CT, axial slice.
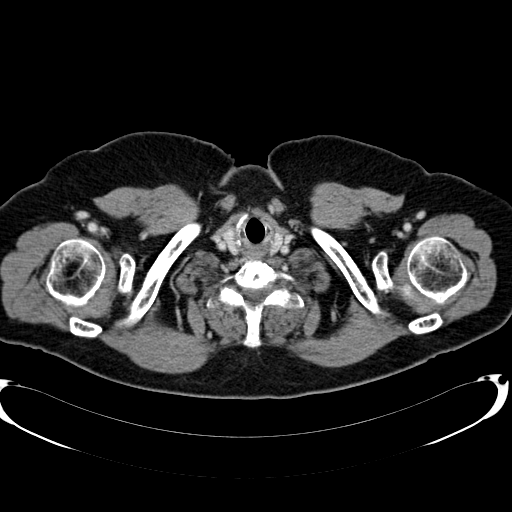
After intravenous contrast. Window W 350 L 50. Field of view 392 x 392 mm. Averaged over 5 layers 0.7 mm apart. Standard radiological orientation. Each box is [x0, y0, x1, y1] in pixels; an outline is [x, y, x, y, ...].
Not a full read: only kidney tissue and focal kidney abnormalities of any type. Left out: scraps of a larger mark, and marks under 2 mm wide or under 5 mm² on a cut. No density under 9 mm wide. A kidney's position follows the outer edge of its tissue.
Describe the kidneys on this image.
No kidney is on this slice, which lies roughly 24 cm above the level of the kidneys.